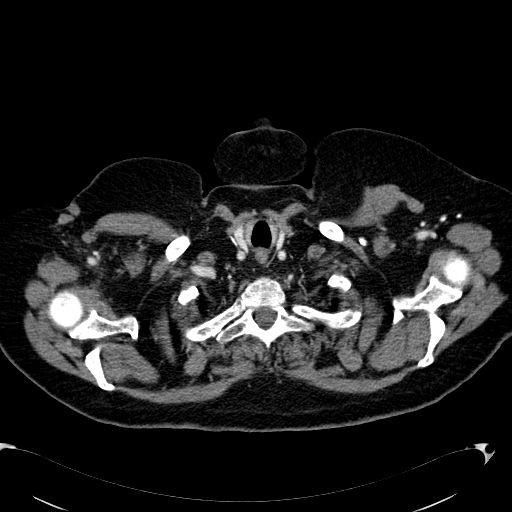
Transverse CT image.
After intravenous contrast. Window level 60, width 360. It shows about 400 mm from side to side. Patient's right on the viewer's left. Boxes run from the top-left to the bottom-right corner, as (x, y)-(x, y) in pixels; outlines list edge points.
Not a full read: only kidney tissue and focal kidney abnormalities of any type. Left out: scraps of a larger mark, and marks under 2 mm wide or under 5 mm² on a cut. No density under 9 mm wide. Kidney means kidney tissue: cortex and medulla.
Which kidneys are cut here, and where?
No kidney is on this slice, which lies roughly 24 cm above the level of the kidneys.
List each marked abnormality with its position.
None.